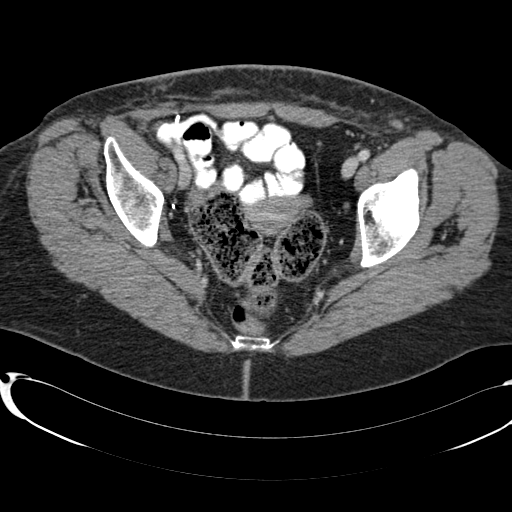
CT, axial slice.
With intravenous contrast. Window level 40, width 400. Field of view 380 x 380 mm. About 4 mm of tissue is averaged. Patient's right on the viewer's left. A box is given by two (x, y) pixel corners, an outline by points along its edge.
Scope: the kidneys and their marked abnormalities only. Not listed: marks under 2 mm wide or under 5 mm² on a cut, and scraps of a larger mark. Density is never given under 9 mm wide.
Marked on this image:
This slice is roughly 10 cm below the level of the kidneys and shows no kidney.